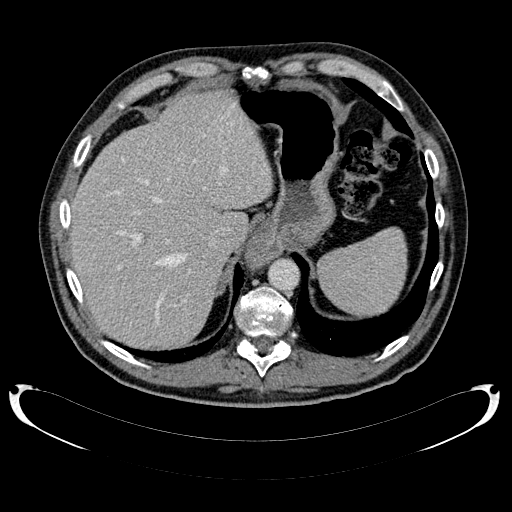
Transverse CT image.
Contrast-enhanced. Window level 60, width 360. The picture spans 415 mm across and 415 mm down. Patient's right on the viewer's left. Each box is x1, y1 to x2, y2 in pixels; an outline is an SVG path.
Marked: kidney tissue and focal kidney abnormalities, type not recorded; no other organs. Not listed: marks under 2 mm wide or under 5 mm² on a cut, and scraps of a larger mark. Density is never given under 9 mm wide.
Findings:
This slice is roughly 4 cm above the level of the kidneys and shows no kidney.